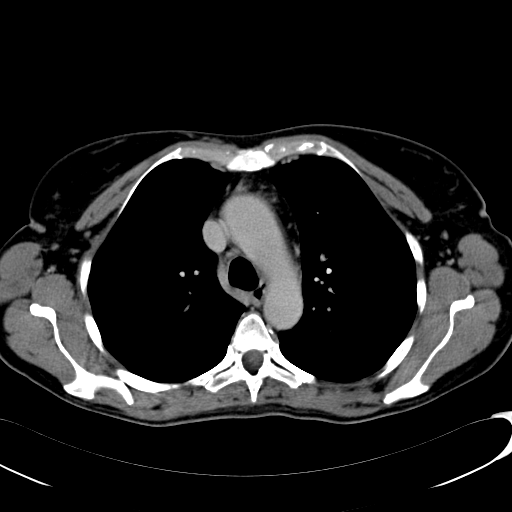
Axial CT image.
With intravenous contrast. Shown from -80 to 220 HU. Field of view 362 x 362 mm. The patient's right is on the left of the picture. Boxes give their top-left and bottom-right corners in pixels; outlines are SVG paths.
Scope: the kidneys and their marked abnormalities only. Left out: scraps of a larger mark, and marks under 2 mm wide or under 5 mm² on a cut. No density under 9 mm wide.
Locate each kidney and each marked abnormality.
The slice lies above the level of the kidneys, by roughly 15 cm; no kidney tissue is cut.